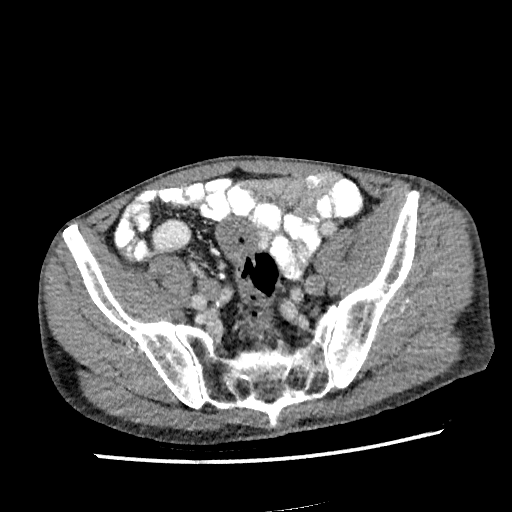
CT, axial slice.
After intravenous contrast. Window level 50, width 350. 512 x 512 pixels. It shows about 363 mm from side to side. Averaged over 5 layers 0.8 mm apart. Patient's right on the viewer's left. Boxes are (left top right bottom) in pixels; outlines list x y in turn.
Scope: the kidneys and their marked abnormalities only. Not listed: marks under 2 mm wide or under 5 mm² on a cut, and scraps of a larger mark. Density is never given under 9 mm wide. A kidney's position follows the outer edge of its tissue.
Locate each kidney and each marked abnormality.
This slice is about 7 cm below the level of the kidneys and shows no kidney.